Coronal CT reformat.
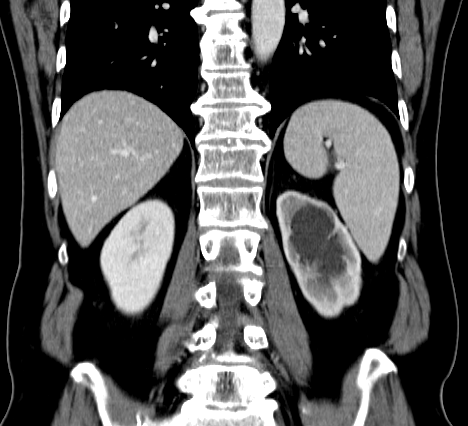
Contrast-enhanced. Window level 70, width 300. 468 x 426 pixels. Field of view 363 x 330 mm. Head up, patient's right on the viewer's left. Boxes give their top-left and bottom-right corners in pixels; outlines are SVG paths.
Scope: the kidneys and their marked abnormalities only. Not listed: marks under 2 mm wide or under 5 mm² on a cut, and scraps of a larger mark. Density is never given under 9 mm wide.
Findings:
Right kidney tissue: x1=98 y1=197 x2=177 y2=316. The left renal parenchyma is at x1=274 y1=188 x2=363 y2=320.
No focal abnormality is recorded in either kidney on this cut.